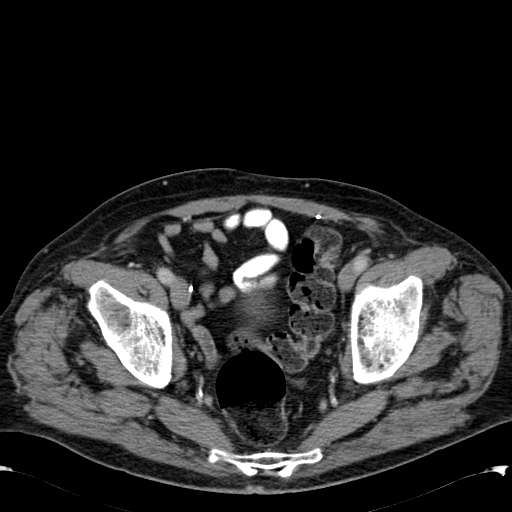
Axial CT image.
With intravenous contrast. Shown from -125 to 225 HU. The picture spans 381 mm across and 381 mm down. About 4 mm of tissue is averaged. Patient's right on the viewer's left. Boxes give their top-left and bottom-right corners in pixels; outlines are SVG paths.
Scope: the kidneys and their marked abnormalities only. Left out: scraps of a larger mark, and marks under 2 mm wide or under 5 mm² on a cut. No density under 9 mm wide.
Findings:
This slice is about 15 cm below the level of the kidneys and shows no kidney.